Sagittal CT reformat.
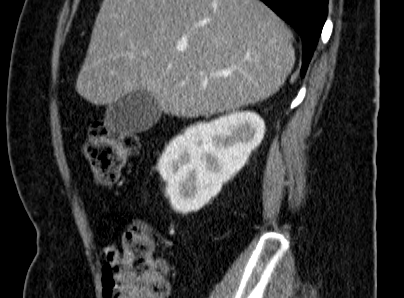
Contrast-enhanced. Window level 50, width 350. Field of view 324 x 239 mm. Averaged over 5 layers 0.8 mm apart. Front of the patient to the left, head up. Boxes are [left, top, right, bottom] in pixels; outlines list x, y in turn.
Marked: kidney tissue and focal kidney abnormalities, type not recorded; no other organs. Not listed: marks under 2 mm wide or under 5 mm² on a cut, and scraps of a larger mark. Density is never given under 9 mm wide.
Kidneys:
Right kidney [158, 110, 266, 214].